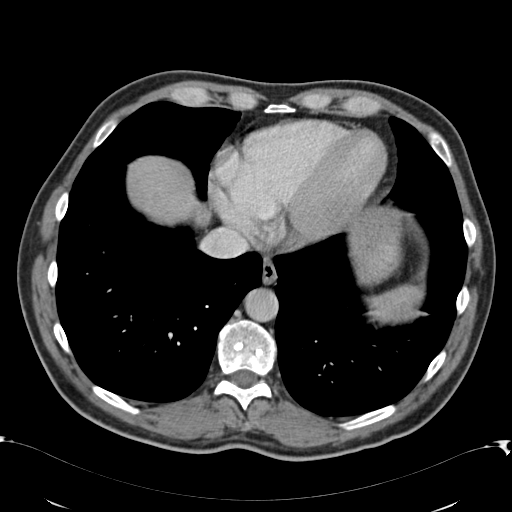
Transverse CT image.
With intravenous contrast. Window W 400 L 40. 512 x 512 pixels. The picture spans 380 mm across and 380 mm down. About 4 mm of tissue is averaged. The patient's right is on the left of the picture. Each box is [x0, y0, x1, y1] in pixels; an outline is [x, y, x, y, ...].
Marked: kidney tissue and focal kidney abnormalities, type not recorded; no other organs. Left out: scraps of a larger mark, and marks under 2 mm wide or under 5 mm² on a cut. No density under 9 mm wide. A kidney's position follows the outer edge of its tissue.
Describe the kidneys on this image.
The slice lies above the level of the kidneys, by about 4 cm; no kidney tissue is cut.